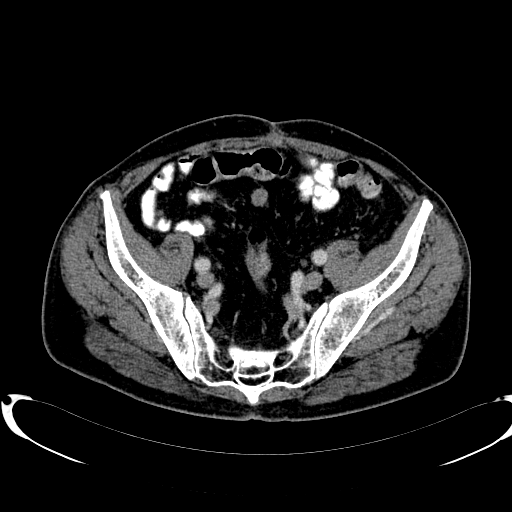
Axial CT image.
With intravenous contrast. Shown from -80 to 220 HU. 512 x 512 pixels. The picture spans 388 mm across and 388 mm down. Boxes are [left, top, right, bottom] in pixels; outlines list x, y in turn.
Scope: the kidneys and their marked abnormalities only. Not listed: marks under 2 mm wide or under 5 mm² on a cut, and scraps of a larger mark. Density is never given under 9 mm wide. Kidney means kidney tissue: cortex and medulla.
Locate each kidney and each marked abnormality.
No kidney is on this slice, which lies about 8 cm below the level of the kidneys.